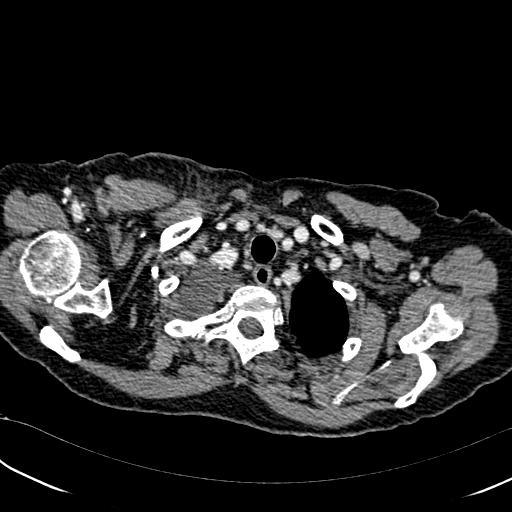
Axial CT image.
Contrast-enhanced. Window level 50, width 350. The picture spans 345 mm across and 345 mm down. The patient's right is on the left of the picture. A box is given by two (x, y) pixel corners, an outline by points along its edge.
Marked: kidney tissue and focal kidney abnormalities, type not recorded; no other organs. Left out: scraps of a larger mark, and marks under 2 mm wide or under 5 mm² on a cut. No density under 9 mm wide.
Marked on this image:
No kidney is on this slice, which lies roughly 24 cm above the level of the kidney.